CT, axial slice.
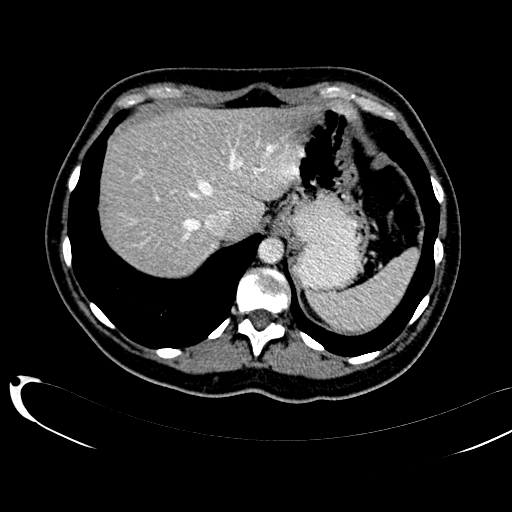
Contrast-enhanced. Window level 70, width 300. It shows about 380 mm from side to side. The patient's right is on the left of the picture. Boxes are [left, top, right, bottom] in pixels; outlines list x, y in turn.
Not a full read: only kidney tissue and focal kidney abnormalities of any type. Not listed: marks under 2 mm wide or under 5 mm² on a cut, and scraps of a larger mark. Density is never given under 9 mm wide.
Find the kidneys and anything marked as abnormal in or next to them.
No kidney is on this slice, which lies less than 3 cm above the level of the kidneys.